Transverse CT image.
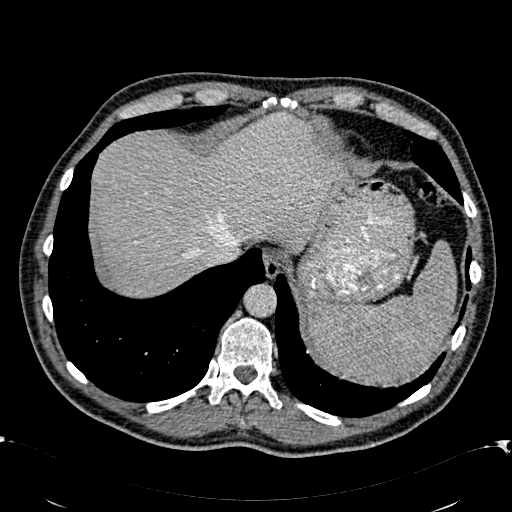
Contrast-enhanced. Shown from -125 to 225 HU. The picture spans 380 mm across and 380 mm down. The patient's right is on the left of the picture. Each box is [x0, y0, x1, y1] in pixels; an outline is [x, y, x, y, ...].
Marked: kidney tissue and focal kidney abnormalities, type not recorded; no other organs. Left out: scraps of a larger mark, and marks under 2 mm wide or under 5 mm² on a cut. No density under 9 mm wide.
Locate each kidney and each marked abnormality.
No kidney is on this slice, which lies less than 3 cm above the level of the kidneys.